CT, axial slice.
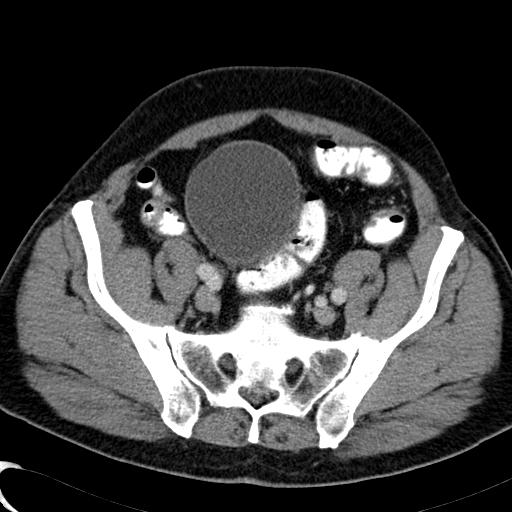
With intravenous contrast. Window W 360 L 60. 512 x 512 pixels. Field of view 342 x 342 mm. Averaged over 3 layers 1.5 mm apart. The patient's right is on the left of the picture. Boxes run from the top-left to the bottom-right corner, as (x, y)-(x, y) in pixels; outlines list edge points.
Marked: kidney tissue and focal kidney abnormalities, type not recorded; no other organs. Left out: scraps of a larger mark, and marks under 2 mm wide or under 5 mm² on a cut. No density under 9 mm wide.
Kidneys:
No kidney is on this slice, which lies roughly 7 cm below the level of the kidneys.